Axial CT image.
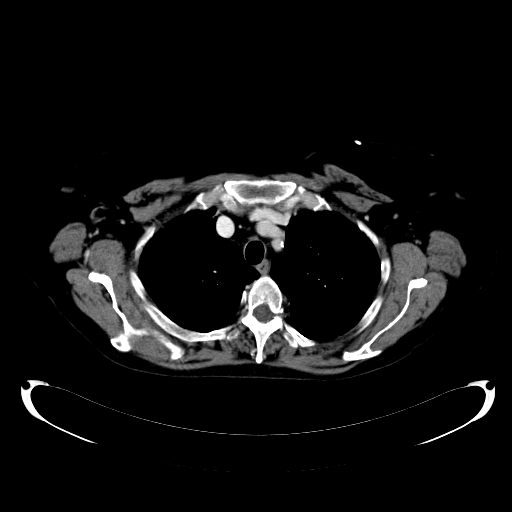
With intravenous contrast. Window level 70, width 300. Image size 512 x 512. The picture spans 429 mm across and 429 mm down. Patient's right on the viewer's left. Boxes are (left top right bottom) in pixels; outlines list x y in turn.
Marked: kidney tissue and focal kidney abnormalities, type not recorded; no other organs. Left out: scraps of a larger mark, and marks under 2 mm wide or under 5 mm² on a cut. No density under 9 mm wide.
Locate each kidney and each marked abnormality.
The slice lies above the level of the kidney, by roughly 20 cm; no kidney tissue is cut.